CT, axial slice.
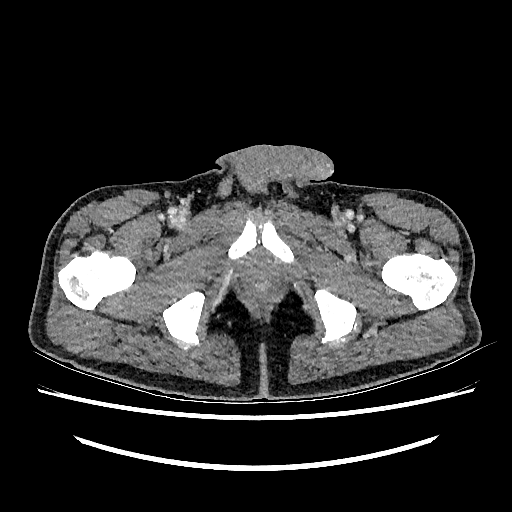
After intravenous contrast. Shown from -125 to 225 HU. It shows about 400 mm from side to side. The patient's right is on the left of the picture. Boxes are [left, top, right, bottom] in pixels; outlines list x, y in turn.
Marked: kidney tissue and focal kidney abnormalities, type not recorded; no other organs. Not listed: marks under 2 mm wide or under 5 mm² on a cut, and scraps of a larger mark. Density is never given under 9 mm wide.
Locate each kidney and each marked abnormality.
This slice is roughly 21 cm below the level of the kidneys and shows no kidney.